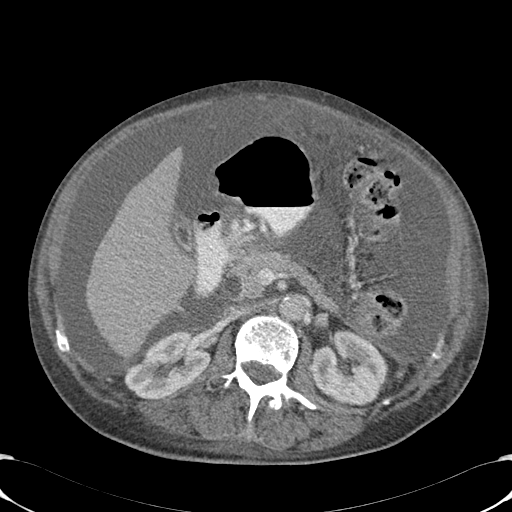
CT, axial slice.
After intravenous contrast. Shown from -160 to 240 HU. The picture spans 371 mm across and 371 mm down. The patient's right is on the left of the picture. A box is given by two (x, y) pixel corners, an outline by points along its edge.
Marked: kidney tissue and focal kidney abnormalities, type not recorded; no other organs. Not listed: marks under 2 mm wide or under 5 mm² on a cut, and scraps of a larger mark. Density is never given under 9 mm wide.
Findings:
Right kidney (125, 331)-(212, 401). Left kidney tissue: (310, 330)-(386, 406).
No focal abnormality is marked in either kidney on this image.